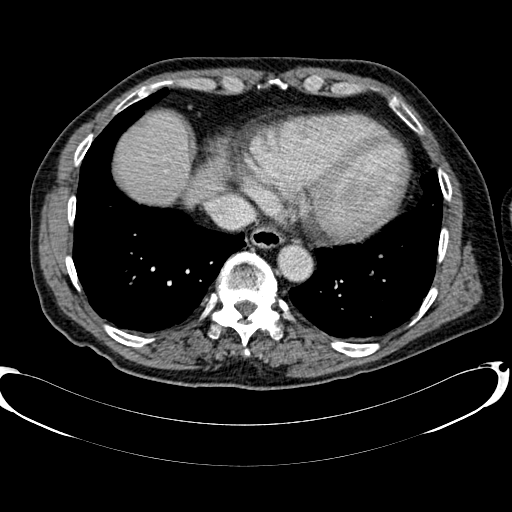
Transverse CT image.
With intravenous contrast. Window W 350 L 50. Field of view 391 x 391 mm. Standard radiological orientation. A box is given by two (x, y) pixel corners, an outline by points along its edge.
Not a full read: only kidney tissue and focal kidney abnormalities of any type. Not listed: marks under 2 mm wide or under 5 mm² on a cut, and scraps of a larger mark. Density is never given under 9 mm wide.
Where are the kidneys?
No kidney is on this slice, which lies roughly 6 cm above the level of the kidneys.
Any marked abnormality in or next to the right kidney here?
No.
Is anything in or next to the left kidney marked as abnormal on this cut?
No.